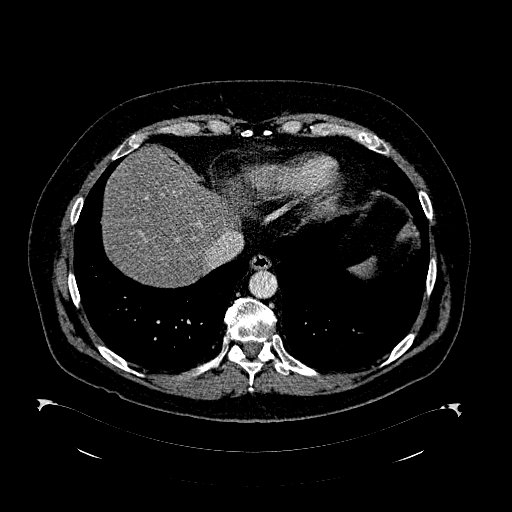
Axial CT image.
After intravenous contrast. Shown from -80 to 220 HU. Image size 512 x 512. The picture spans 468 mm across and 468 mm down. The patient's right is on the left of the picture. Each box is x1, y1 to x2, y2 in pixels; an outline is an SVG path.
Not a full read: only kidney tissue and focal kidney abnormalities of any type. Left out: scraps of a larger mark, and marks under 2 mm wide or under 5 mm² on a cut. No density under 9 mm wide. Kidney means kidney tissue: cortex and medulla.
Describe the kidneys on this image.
No kidney is on this slice, which lies roughly 6 cm above the level of the kidneys.